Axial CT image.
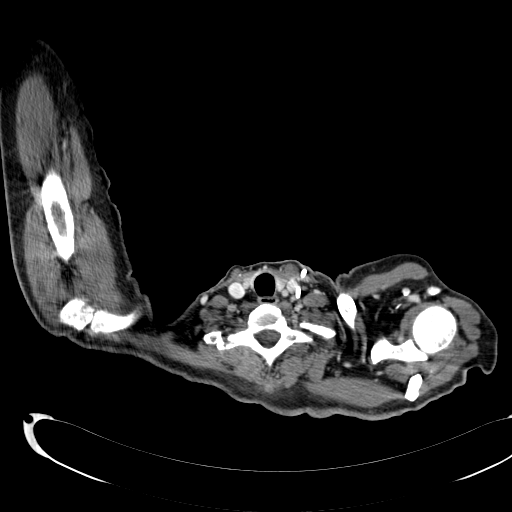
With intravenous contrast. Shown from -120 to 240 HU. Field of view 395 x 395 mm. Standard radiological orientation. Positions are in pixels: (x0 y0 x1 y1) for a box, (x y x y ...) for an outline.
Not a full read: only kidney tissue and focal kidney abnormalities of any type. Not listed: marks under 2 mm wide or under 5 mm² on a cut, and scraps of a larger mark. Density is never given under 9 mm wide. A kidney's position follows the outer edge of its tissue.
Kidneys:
The slice lies above the level of the kidneys, by roughly 23 cm; no kidney tissue is cut.